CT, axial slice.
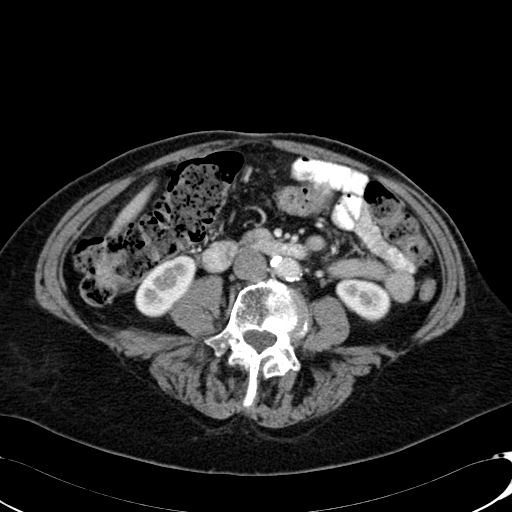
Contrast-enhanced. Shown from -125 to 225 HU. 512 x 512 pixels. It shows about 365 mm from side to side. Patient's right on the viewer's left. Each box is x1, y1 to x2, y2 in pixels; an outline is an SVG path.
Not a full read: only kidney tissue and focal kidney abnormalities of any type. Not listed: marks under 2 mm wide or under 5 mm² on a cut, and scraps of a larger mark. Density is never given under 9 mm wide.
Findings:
The right renal parenchyma is at x1=134 y1=254 x2=198 y2=318, cut through its lower pole. Left kidney tissue: x1=335 y1=278 x2=392 y2=322, at the level of its lower pole.
No abnormality is recorded in the left kidney on this cut.